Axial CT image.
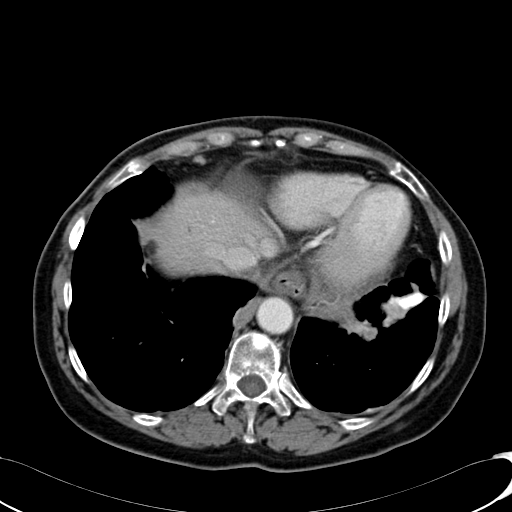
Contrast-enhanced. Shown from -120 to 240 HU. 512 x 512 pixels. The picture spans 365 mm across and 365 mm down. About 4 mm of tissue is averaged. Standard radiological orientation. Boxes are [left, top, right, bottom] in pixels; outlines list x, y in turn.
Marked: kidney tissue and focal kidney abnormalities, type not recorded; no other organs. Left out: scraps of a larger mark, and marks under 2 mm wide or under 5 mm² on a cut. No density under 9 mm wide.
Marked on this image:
No kidney is on this slice, which lies roughly 3 cm above the level of the kidneys.